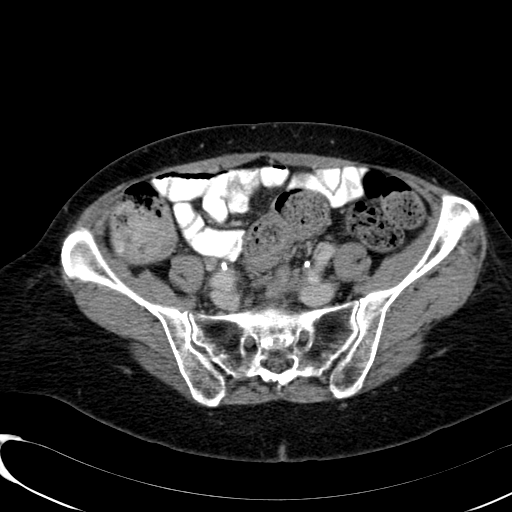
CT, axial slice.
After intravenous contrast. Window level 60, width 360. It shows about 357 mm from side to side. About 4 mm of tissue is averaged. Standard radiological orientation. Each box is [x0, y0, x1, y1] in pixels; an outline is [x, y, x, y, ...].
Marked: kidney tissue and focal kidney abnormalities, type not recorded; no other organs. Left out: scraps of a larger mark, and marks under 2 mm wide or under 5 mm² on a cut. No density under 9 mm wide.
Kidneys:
This slice is about 8 cm below the level of the kidneys and shows no kidney.